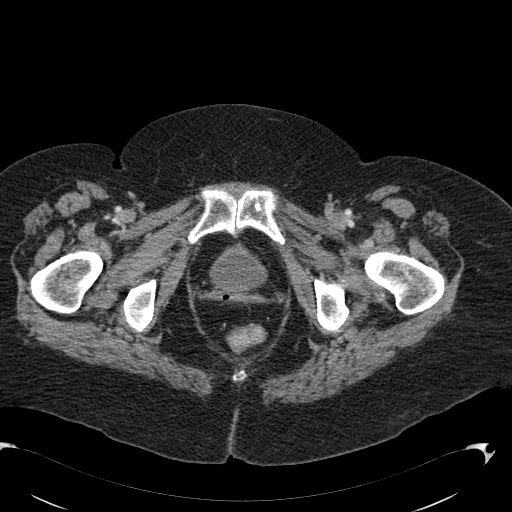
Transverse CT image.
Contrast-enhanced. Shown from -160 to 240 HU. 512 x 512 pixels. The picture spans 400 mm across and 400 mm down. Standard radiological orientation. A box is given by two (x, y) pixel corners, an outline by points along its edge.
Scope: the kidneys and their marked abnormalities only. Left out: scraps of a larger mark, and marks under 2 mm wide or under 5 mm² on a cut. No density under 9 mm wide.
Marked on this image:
This slice is roughly 20 cm below the level of the kidneys and shows no kidney.